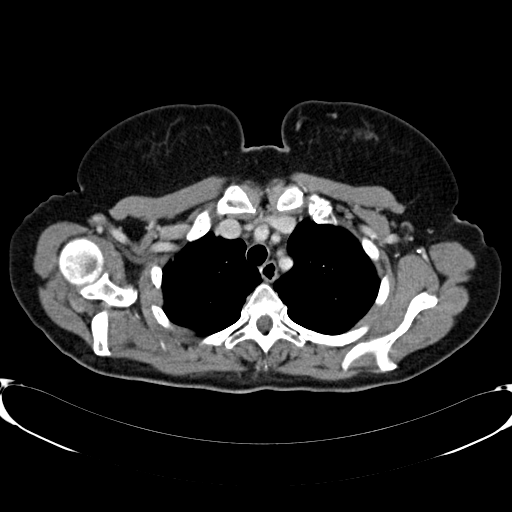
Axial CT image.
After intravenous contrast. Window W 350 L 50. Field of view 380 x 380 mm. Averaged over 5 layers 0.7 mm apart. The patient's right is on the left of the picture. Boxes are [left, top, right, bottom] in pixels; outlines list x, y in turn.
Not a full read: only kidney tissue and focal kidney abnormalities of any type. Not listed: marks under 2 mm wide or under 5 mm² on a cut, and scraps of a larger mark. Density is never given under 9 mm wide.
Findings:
This slice is about 17 cm above the level of the kidneys and shows no kidney.